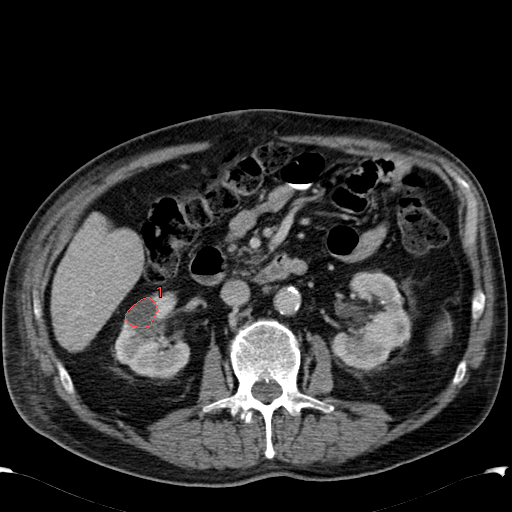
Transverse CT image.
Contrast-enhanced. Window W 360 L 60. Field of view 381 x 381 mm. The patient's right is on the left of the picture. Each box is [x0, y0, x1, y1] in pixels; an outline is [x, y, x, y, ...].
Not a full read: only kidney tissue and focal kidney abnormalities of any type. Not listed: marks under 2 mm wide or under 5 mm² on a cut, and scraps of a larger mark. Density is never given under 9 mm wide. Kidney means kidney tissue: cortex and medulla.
Right kidney tissue: outline [165, 292, 171, 292, 174, 295, 176, 304, 174, 306, 173, 312, 157, 324, 157, 347, 159, 349, 166, 349, 178, 342, 183, 342, 187, 344, 190, 348, 190, 359, 187, 366, 179, 371, 173, 377, 160, 378, 139, 375, 129, 366, 121, 364, 119, 362, 118, 357, 116, 355, 115, 343, 117, 337, 121, 332, 123, 322, 127, 318, 128, 321, 133, 325, 145, 326, 150, 324, 150, 321, 155, 311, 157, 310, 154, 304, 148, 298, 151, 296, 163, 294]; the slice crosses its interpolar region. Left kidney tissue: outline [359, 273, 383, 274, 391, 278, 395, 282, 396, 288, 402, 297, 402, 306, 409, 316, 411, 326, 411, 337, 407, 340, 405, 339, 401, 347, 393, 349, 387, 359, 381, 365, 372, 370, 352, 368, 348, 366, 340, 357, 334, 353, 331, 345, 331, 341, 341, 333, 347, 333, 352, 337, 362, 339, 366, 327, 375, 320, 375, 315, 377, 313, 380, 313, 385, 307, 381, 299, 376, 295, 368, 293, 355, 293, 352, 290, 351, 281, 354, 276].
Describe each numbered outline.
1. 23 x 18 mm abnormality of the right kidney, anterior part, average density 20 HU, near water density, lower than the kidney tissue beside it (about 85 HU).
Marked but not outlined on the picture:
6 x 6 mm abnormality of the left kidney, posterolateral part, at [402, 338, 411, 348].